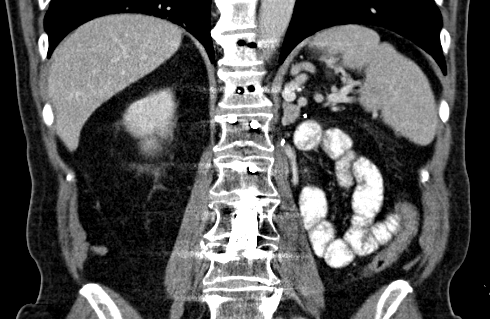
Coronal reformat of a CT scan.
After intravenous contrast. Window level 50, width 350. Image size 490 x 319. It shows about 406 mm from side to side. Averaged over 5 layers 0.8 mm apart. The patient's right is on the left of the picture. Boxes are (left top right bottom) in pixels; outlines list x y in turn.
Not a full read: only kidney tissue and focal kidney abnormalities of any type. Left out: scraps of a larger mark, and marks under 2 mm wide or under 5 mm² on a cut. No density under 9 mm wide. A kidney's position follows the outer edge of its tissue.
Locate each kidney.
The right renal parenchyma is at (124 91 177 153). No left kidney on this image.
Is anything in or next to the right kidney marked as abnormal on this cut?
No. No focal abnormality is recorded in the right kidney on this cut.
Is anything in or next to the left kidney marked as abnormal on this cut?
No.